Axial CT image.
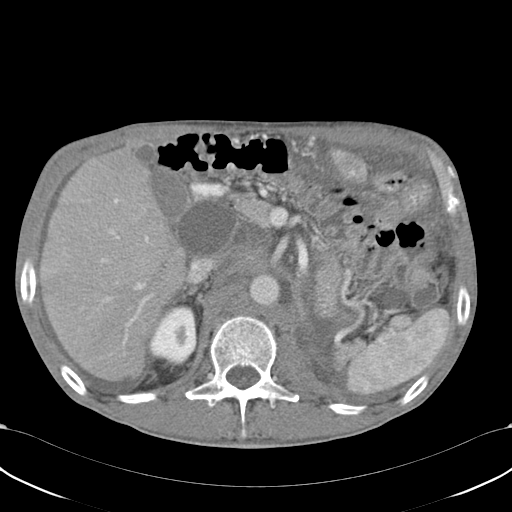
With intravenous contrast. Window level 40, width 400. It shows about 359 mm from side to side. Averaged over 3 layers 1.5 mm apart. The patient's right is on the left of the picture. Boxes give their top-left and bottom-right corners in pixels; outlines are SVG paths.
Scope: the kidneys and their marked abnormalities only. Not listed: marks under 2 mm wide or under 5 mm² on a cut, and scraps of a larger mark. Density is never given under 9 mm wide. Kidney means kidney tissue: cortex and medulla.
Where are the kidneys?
Right kidney tissue: outline M180 308H185L193 312L195 322V347L185 361L175 362L171 361L169 358L155 355L153 350L151 349V339L154 336L155 329L163 320L165 315L169 314L174 309Z, cut through its upper third. No left kidney on this image.
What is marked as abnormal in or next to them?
The right kidney shows no marked focal abnormality here.